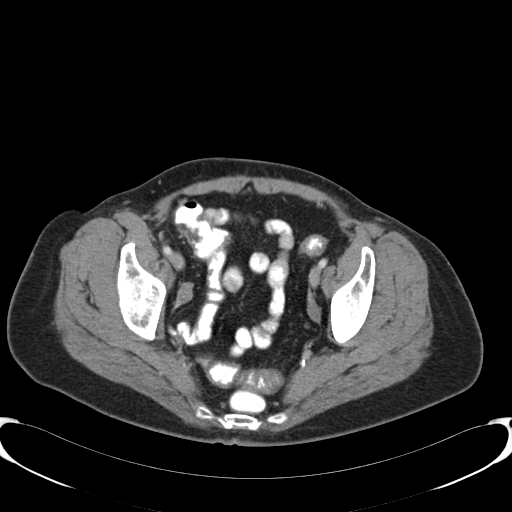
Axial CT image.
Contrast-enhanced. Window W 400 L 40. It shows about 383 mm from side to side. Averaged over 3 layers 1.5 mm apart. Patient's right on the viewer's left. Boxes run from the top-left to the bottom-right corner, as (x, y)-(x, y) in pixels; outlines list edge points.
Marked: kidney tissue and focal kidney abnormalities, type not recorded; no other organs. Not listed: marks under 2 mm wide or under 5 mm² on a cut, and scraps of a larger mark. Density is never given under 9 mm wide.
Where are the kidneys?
This slice is roughly 12 cm below the level of the kidneys and shows no kidney.
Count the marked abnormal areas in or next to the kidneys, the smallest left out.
None.